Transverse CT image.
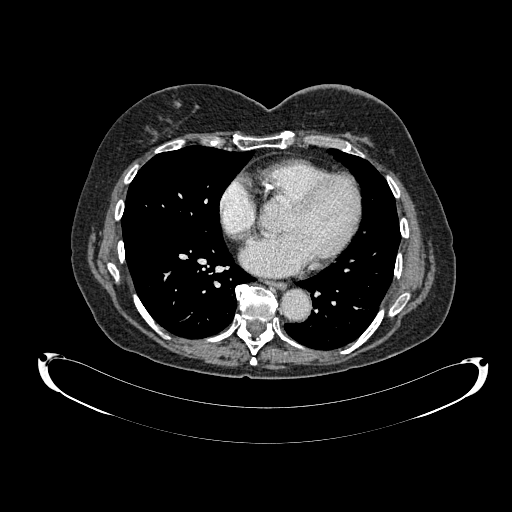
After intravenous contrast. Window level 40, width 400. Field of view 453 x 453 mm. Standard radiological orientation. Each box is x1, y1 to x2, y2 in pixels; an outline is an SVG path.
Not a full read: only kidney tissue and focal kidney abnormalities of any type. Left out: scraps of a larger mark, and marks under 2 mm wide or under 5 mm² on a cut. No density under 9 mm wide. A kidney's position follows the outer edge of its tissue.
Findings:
This slice is roughly 10 cm above the level of the kidneys and shows no kidney.